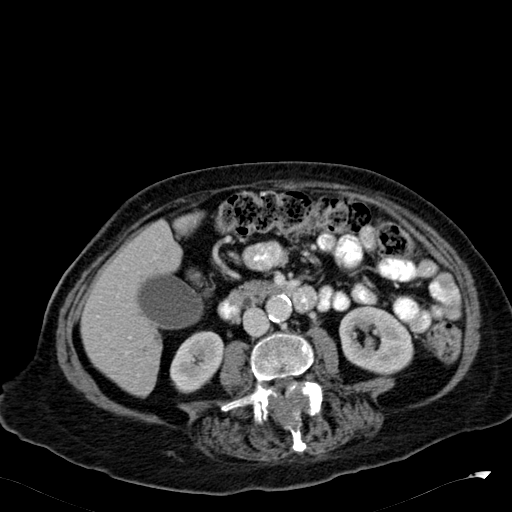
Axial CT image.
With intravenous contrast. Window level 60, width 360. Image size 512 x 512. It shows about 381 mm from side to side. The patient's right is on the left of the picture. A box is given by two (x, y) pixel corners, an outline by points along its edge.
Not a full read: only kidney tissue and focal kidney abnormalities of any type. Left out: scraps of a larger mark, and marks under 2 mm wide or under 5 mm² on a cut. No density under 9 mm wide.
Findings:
The right renal parenchyma is at (168, 329)-(226, 394); the slice crosses its lower pole. Left kidney (337, 304)-(415, 376).
No abnormality is recorded in either kidney on this cut.